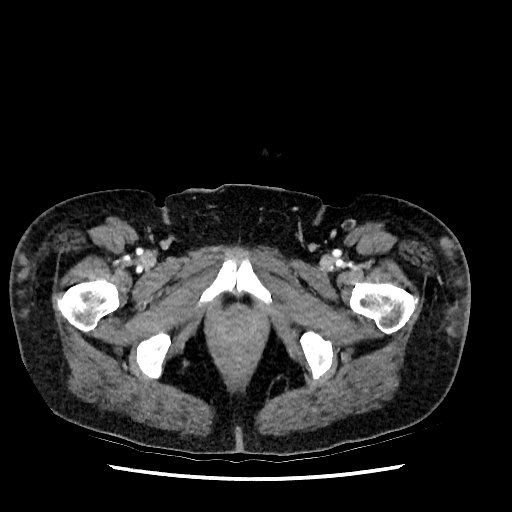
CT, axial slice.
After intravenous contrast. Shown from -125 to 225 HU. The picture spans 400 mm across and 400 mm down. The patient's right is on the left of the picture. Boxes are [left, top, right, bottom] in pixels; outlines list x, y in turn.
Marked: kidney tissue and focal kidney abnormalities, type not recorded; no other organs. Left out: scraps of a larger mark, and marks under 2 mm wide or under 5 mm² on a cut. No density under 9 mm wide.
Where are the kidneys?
The slice lies below the level of the kidneys, by about 17 cm; no kidney tissue is cut.
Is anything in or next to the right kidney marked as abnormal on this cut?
No.
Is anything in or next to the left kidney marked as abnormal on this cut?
No.